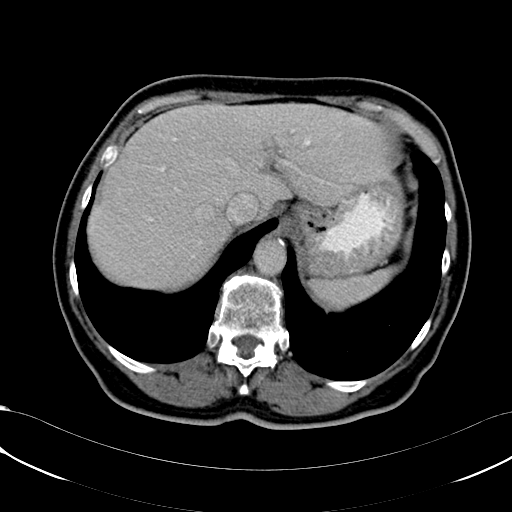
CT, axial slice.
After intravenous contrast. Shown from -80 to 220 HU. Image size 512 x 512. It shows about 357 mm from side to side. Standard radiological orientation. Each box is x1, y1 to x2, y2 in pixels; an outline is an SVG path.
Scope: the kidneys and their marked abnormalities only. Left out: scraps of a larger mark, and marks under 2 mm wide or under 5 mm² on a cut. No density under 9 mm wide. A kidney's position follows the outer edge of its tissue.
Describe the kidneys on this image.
No kidney is on this slice, which lies roughly 5 cm above the level of the kidneys.